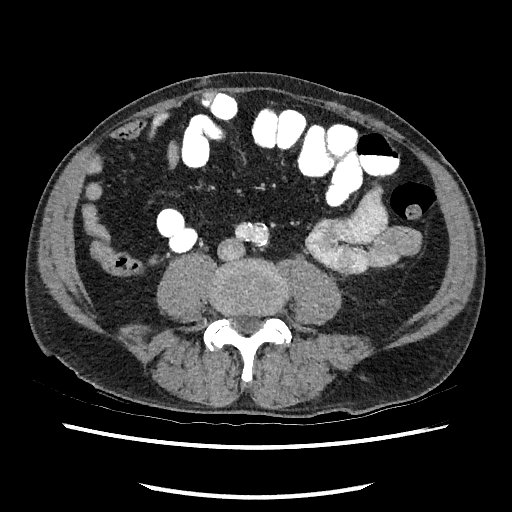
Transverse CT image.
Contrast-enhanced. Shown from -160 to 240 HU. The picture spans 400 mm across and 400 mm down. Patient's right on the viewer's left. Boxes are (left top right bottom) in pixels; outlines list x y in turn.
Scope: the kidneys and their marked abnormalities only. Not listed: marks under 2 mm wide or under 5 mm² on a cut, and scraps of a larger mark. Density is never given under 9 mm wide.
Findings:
The slice lies below the level of the kidneys, by about 3 cm; no kidney tissue is cut.